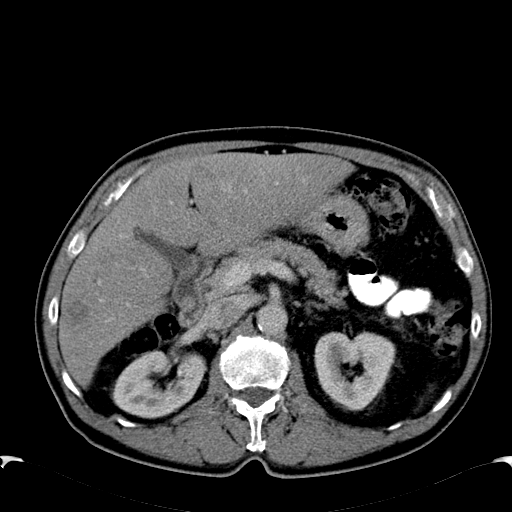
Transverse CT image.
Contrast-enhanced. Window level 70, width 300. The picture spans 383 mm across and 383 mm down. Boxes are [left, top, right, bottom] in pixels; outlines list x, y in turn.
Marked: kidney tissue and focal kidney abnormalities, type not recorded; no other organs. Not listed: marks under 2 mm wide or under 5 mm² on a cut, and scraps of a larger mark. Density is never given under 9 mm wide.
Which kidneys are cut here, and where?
Right kidney tissue: outline [154, 351, 162, 351, 165, 353, 167, 361, 167, 365, 163, 373, 153, 372, 151, 375, 151, 378, 154, 381, 156, 389, 166, 389, 168, 386, 173, 386, 178, 379, 177, 368, 179, 364, 184, 357, 190, 354, 197, 354, 202, 359, 205, 364, 205, 374, 195, 394, 190, 400, 185, 405, 171, 414, 158, 418, 136, 417, 135, 415, 128, 414, 118, 407, 115, 401, 115, 385, 123, 372, 132, 363, 139, 358]; the slice crosses its middle third. Left kidney tissue: outline [329, 333, 341, 333, 351, 341, 355, 336, 360, 334, 373, 333, 387, 338, 394, 347, 393, 362, 381, 389, 371, 402, 366, 405, 367, 406, 359, 410, 350, 410, 350, 408, 334, 400, 324, 389, 320, 382, 315, 364, 315, 347, 322, 339, 322, 337, 325, 337, 325, 335, 328, 335].
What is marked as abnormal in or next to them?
No focal abnormality is marked in either kidney on this image.